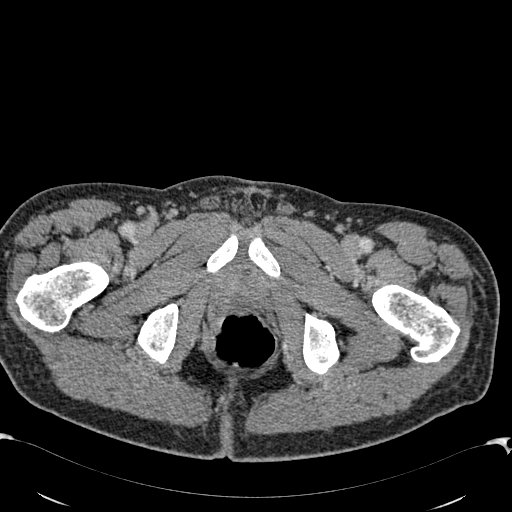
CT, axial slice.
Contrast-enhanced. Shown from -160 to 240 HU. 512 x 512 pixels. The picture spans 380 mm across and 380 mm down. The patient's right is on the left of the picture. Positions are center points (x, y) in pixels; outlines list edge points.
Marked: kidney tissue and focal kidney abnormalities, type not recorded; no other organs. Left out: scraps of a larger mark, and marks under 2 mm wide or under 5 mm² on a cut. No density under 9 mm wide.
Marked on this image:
This slice is about 14 cm below the level of the kidneys and shows no kidney.